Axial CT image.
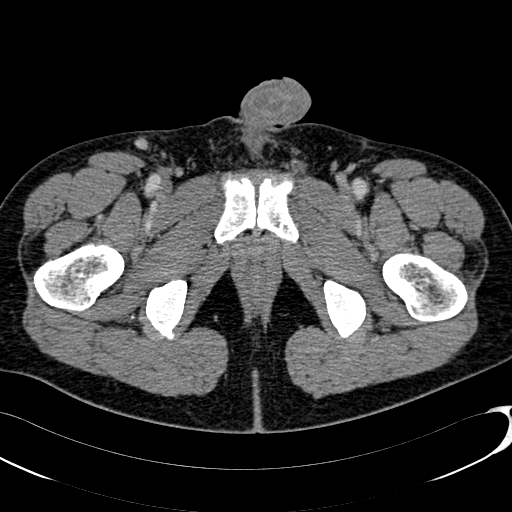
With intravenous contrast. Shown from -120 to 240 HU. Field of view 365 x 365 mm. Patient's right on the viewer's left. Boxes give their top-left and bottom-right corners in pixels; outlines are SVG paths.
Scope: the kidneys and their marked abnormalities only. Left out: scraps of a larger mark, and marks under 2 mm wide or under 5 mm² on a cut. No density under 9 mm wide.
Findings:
No kidney is on this slice, which lies roughly 23 cm below the level of the kidneys.